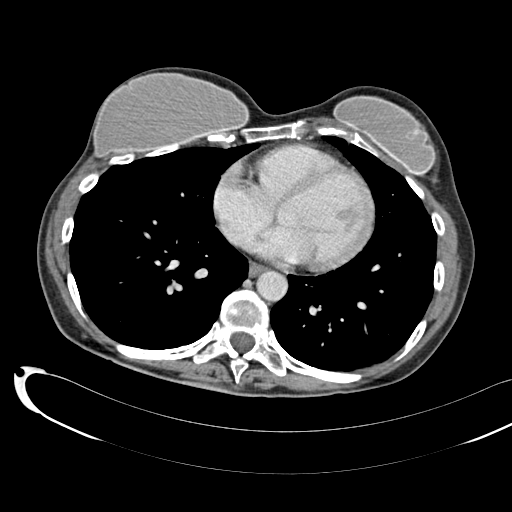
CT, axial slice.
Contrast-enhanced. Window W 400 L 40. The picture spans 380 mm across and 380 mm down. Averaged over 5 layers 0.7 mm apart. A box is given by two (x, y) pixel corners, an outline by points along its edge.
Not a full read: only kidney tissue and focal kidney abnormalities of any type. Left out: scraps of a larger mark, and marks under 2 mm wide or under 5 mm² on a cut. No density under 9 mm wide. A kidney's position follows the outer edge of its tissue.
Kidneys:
The slice lies above the level of the kidneys, by roughly 7 cm; no kidney tissue is cut.